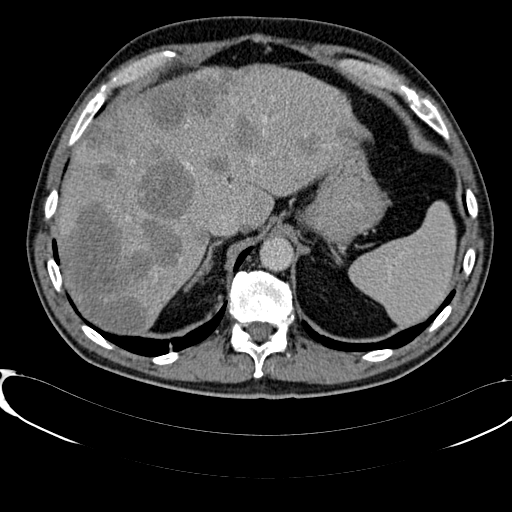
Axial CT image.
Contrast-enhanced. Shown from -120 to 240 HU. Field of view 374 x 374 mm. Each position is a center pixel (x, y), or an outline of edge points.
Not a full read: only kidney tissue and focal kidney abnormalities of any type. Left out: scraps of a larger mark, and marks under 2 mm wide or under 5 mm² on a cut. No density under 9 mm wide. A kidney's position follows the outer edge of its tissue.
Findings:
The slice lies above the level of the kidneys, by less than 3 cm; no kidney tissue is cut.